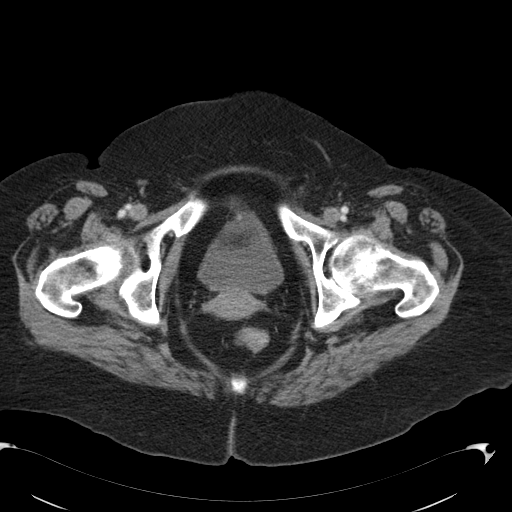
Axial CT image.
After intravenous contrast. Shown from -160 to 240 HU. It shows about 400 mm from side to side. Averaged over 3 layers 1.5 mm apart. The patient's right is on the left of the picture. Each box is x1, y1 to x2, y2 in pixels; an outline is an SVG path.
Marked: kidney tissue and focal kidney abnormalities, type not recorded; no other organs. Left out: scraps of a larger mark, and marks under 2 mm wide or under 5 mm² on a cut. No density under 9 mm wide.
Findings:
This slice is about 19 cm below the level of the kidneys and shows no kidney.